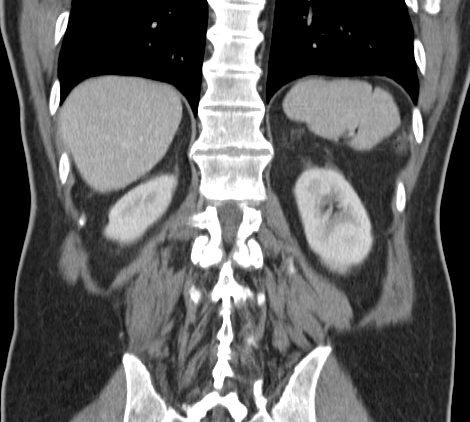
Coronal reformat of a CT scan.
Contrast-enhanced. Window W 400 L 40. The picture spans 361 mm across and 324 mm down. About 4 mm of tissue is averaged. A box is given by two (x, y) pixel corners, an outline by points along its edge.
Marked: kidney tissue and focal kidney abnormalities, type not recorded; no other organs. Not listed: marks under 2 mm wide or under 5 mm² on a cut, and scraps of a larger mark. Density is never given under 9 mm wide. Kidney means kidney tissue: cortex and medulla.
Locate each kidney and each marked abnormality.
The right renal parenchyma is at (104, 174)-(178, 244). The left renal parenchyma is at (292, 166)-(375, 274).
No focal abnormality is recorded in either kidney on this cut.